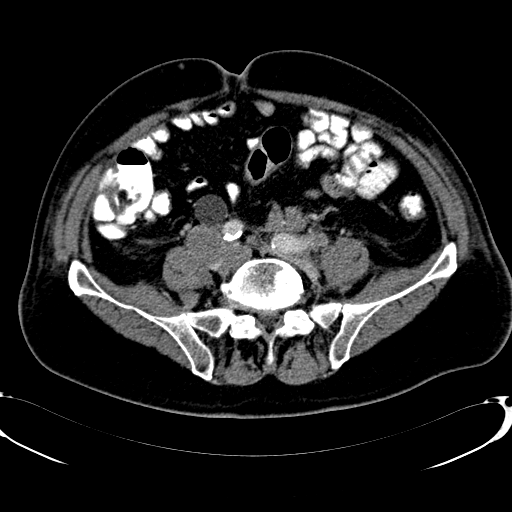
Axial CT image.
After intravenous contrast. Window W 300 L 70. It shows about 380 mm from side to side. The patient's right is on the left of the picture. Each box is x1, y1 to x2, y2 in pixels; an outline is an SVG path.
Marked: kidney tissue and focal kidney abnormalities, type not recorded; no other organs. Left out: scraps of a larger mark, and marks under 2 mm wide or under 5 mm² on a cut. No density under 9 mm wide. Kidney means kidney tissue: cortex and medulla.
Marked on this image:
No kidney is on this slice, which lies roughly 5 cm below the level of the kidneys.